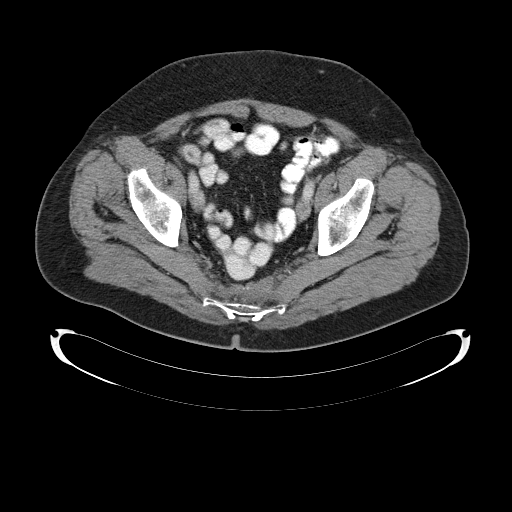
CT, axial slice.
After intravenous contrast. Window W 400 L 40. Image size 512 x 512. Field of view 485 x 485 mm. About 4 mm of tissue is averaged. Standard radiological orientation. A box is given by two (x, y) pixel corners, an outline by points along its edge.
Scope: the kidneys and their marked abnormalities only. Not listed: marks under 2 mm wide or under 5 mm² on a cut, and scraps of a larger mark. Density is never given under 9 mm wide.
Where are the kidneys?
No kidney is on this slice, which lies roughly 12 cm below the level of the kidneys.
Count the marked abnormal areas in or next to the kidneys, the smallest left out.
None.